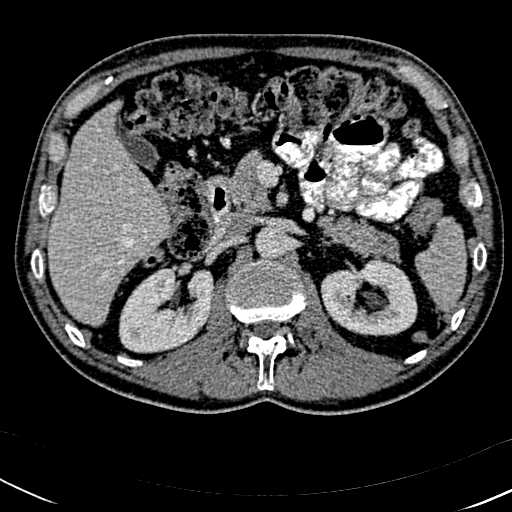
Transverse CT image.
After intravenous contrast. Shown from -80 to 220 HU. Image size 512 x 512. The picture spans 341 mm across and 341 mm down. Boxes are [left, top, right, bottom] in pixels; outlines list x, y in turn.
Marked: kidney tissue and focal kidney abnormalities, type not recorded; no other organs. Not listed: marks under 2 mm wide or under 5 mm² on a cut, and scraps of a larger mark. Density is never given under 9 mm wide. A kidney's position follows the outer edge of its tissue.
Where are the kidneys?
Right kidney tissue: [118, 267, 215, 355], cut through its interpolar region. The left renal parenchyma is at [319, 260, 418, 337].
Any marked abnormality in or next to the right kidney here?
No. No focal abnormality is marked in the right kidney on this image.
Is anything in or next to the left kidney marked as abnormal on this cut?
No. The left kidney shows no marked focal abnormality here.